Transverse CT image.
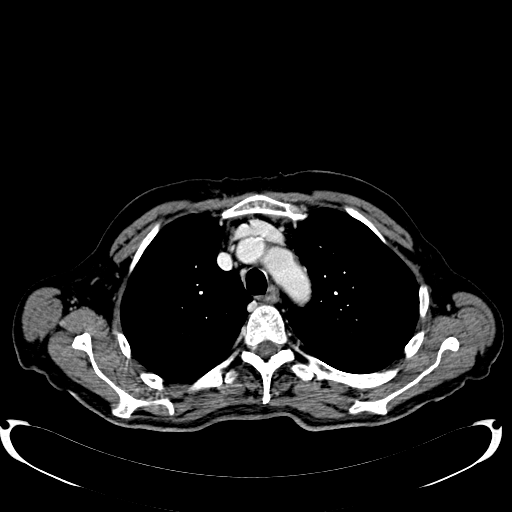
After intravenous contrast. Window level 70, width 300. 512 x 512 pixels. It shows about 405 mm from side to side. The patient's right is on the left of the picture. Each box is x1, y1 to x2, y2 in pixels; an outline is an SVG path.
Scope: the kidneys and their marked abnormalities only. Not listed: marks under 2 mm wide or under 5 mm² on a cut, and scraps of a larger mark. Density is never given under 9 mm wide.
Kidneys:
This slice is roughly 23 cm above the level of the kidney and shows no kidney.